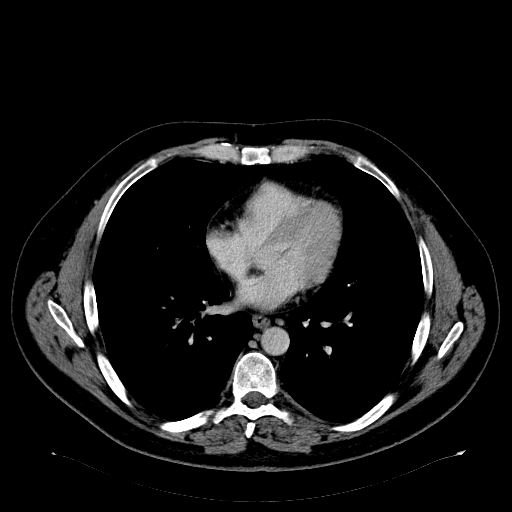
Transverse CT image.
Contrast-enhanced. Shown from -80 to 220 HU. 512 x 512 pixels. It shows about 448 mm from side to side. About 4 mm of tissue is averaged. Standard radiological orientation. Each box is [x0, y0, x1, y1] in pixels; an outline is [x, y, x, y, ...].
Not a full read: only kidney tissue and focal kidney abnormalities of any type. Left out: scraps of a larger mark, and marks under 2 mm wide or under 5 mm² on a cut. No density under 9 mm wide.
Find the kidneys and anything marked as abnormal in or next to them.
No kidney is on this slice, which lies roughly 12 cm above the level of the kidneys.